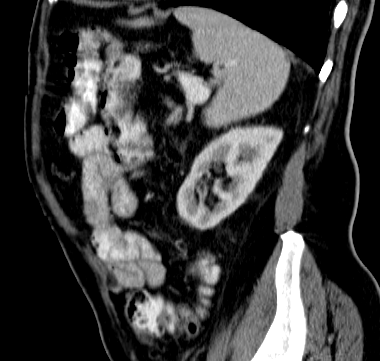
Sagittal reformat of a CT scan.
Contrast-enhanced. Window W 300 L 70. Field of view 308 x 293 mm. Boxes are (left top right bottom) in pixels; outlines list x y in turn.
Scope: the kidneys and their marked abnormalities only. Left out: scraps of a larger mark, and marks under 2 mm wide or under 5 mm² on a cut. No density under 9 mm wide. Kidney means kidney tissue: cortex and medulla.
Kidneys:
Left kidney (175 124 285 233).